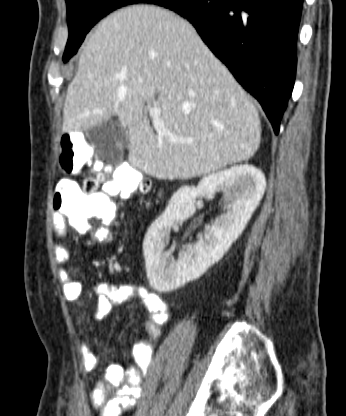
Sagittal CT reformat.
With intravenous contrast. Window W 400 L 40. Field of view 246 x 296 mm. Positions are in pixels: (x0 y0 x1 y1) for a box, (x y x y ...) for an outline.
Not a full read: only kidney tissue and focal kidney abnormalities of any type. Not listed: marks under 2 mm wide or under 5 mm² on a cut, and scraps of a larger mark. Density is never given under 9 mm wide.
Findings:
Right kidney tissue: (141 163 268 295).
The right kidney shows no marked lesion here.